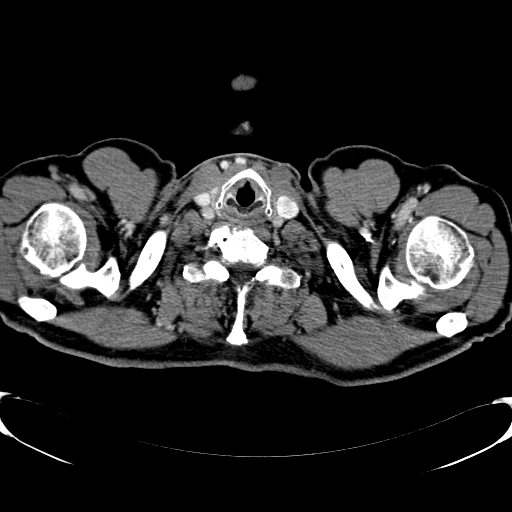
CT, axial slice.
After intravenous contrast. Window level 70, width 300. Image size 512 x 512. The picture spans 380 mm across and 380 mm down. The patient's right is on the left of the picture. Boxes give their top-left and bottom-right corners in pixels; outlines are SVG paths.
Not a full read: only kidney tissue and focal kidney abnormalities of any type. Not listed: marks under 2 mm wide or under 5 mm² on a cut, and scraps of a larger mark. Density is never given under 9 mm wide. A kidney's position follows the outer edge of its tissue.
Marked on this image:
No kidney is on this slice, which lies about 30 cm above the level of the kidneys.